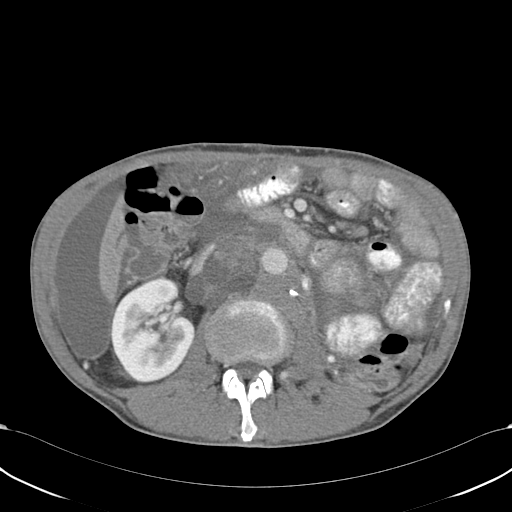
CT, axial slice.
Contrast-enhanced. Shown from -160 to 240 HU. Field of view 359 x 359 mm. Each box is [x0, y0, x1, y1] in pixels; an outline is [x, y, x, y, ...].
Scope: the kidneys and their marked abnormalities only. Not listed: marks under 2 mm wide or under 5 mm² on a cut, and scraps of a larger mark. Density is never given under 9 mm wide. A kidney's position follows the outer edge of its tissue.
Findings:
Right kidney tissue: [110, 278, 196, 383]; the slice crosses its mid portion. The left renal fossa holds no kidney.
No focal abnormality is recorded in the right kidney on this cut.